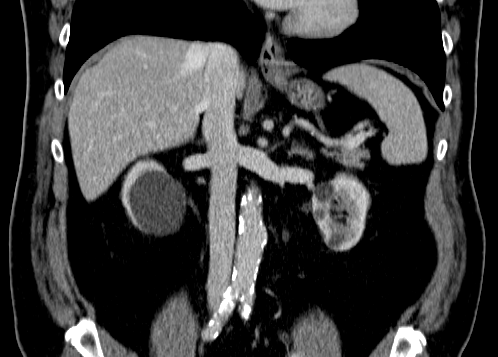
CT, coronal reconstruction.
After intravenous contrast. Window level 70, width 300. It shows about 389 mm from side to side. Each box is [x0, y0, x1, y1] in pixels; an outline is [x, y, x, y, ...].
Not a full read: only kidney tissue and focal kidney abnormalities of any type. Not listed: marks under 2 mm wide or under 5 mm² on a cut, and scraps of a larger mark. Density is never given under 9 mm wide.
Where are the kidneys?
Right kidney tissue: outline [152, 161, 155, 161, 158, 165, 161, 166, 164, 169, 162, 171, 160, 169, 151, 169, 143, 173, 141, 177, 139, 177, 135, 180, 134, 186, 129, 195, 131, 210, 142, 227, 142, 230, 140, 230, 135, 228, 131, 224, 126, 215, 123, 203, 124, 196, 122, 194, 122, 186, 126, 175, 136, 163, 138, 162, 147, 163]. Left kidney tissue: outline [340, 174, 352, 176, 363, 184, 368, 194, 369, 205, 362, 238, 351, 250, 338, 253, 335, 250, 341, 246, 345, 238, 343, 236, 332, 236, 329, 239, 328, 243, 325, 242, 320, 228, 316, 221, 320, 221, 325, 216, 325, 213, 323, 210, 320, 209, 312, 211, 312, 196, 314, 195, 320, 202, 332, 201, 334, 198, 334, 186, 331, 184, 331, 181, 337, 175].
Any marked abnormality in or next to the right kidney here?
Yes. Focal abnormality of the right kidney, at [119, 193, 125, 199]; seen only at its margin on this cut. Focal abnormality of the right kidney, medial part, 54 mm, outline [150, 169, 161, 169, 168, 173, 182, 185, 186, 197, 185, 213, 179, 230, 174, 234, 163, 237, 155, 237, 146, 234, 134, 217, 130, 208, 129, 193, 134, 185, 135, 179, 141, 176, 142, 173, 145, 171]; mean about 10 HU, near water density, lower than the kidney tissue beside it (about 110 HU). Right renal focal abnormality, at [139, 153, 151, 164]; only its edge is cut here.
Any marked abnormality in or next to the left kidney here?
Yes. The left kidney has a focal abnormality of 18 mm, medial part, at [312, 181, 336, 203]; mean about 5 HU, hypodense to the adjacent parenchyma (80 HU). The left kidney has a focal abnormality of 10 mm, medial part, at [313, 208, 326, 222]; mean about 25 HU, lower than the kidney tissue beside it (about 85 HU). 15 mm focal abnormality of the left kidney, lower pole, at [327, 235, 346, 250]; mean about 15 HU, near water density, darker than the nearby kidney tissue (about 75 HU).